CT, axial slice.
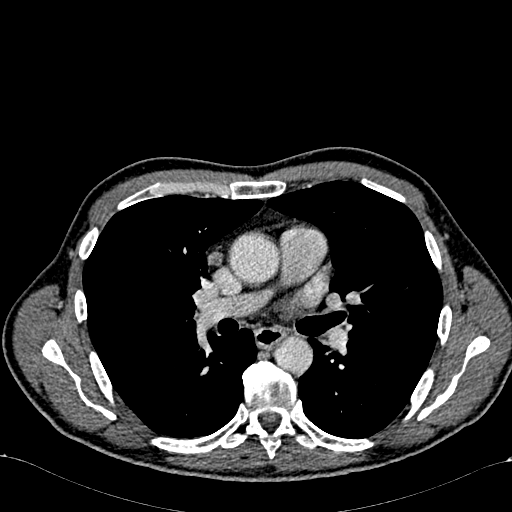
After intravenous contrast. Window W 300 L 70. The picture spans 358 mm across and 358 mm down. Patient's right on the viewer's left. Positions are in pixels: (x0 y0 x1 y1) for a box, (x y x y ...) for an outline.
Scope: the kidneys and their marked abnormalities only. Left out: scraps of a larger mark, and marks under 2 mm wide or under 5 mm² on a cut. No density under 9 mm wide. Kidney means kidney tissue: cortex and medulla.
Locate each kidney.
The slice lies above the level of the kidney, by roughly 15 cm; no kidney tissue is cut.
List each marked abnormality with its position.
None.